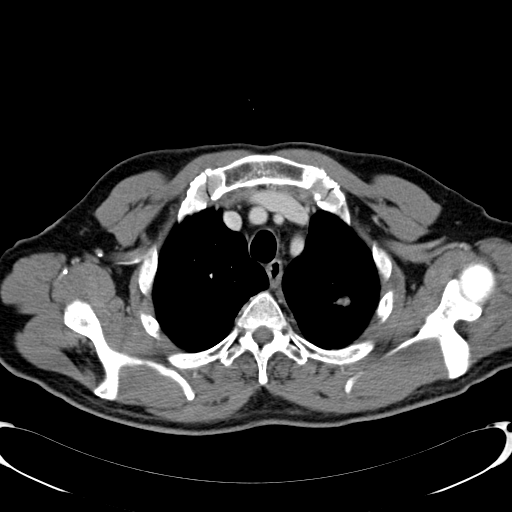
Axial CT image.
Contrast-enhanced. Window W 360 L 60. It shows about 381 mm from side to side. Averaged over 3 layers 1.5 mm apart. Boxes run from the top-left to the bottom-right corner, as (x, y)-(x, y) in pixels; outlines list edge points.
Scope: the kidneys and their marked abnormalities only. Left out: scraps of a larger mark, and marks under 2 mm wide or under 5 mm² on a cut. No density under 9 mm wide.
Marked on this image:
The slice lies above the level of the kidneys, by roughly 24 cm; no kidney tissue is cut.